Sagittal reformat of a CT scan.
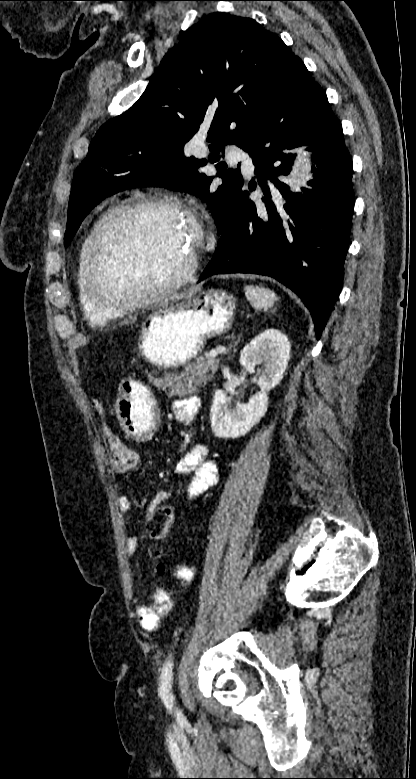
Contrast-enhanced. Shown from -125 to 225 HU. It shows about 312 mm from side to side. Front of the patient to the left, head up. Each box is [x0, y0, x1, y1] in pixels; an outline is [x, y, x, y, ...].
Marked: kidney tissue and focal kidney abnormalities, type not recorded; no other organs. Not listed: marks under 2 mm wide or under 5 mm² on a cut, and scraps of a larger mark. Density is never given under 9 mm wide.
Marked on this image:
Left kidney tissue: outline [273, 329, 277, 329, 284, 333, 288, 338, 291, 352, 281, 382, 268, 394, 266, 400, 268, 407, 263, 417, 245, 435, 236, 438, 222, 438, 215, 435, 211, 429, 210, 420, 211, 404, 215, 393, 219, 390, 227, 392, 230, 396, 229, 405, 231, 406, 233, 403, 243, 404, 247, 402, 253, 394, 260, 390, 252, 370, 246, 368, 241, 364, 241, 352, 244, 346, 259, 334].
No focal lesion is recorded in the left kidney on this cut.